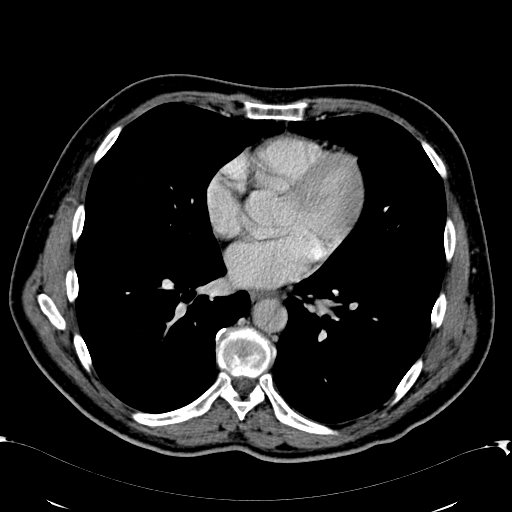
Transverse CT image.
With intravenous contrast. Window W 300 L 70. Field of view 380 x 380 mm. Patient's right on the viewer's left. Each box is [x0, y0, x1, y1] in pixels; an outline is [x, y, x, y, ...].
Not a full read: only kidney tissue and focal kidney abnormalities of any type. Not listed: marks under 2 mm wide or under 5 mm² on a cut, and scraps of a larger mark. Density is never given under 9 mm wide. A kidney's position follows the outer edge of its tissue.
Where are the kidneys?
The slice lies above the level of the kidneys, by about 9 cm; no kidney tissue is cut.
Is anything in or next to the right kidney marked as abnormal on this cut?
No.
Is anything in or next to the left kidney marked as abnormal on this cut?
No.